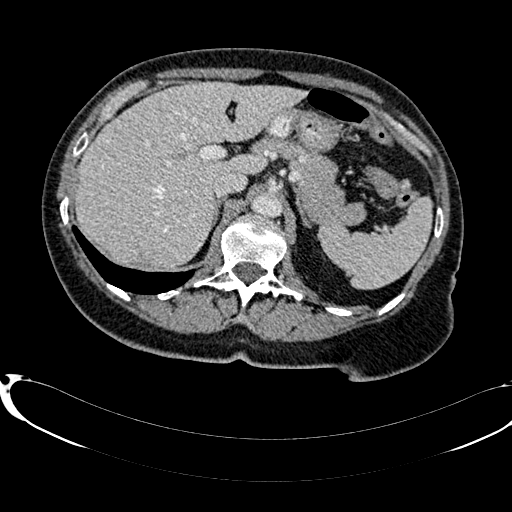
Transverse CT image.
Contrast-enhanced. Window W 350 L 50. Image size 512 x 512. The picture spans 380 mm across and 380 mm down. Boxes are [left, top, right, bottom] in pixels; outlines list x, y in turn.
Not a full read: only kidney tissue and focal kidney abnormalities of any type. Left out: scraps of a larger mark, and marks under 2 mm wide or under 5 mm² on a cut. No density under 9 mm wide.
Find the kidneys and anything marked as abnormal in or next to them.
No kidney is on this slice, which lies less than 3 cm above the level of the kidneys.